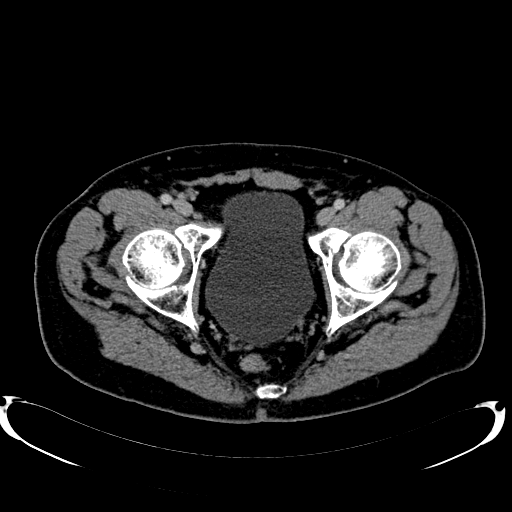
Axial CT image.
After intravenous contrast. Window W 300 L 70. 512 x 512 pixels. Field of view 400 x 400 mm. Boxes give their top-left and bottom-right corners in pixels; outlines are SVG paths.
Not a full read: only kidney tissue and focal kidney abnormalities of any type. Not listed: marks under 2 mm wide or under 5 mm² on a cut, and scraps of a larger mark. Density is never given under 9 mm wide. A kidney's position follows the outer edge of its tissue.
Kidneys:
No kidney is on this slice, which lies about 16 cm below the level of the kidneys.